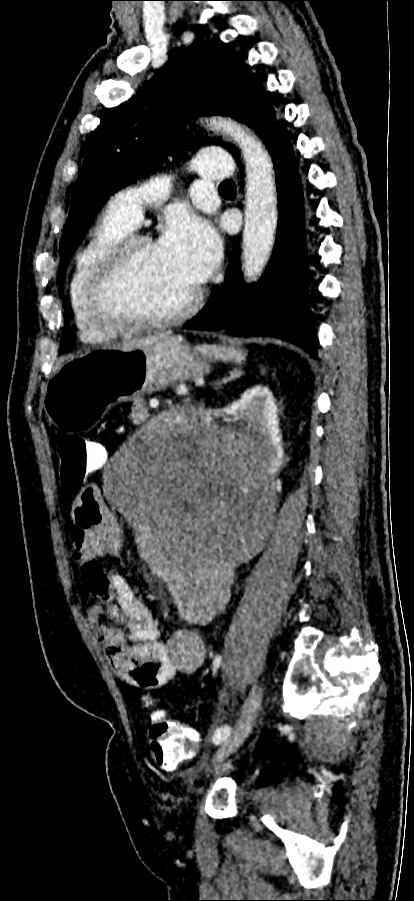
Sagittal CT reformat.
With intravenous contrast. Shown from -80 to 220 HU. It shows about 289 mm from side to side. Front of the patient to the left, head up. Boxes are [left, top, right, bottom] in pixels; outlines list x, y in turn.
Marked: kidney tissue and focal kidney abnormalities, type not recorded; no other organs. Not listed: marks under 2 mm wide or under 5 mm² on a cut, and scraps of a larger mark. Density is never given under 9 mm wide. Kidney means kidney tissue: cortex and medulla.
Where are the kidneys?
Left kidney tissue: outline [256, 385, 267, 386, 272, 391, 278, 404, 278, 420, 282, 438, 281, 463, 275, 463, 276, 459, 273, 457, 270, 457, 263, 453, 259, 453, 257, 450, 261, 447, 261, 446, 253, 438, 246, 438, 245, 435, 242, 433, 234, 432, 231, 429, 220, 427, 212, 422, 206, 421, 208, 416, 208, 414, 206, 411, 207, 410, 220, 409, 225, 407, 236, 400, 243, 392].
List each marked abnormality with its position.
The left kidney has a focal abnormality of 155 mm, outline [182, 403, 194, 403, 205, 409, 209, 414, 206, 419, 209, 422, 213, 422, 219, 426, 232, 429, 235, 432, 244, 433, 248, 438, 256, 439, 256, 441, 262, 447, 257, 450, 261, 453, 264, 453, 272, 457, 276, 457, 277, 458, 275, 462, 280, 463, 277, 477, 279, 481, 277, 492, 279, 498, 276, 500, 275, 524, 270, 541, 250, 561, 243, 564, 234, 572, 230, 588, 229, 602, 227, 604, 228, 607, 220, 612, 210, 622, 203, 625, 191, 624, 184, 620, 181, 614, 175, 608, 170, 593, 170, 589, 144, 562, 139, 555, 135, 545, 133, 531, 126, 524, 127, 519, 124, 518, 120, 512, 114, 510, 107, 500, 103, 490, 103, 475, 106, 466, 110, 462, 111, 458, 116, 454, 116, 452, 131, 435, 142, 425, 166, 409]; attenuation near 55 HU, similar to the adjacent parenchyma (45 HU).